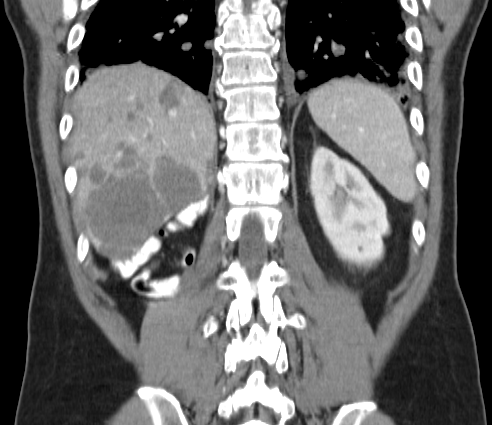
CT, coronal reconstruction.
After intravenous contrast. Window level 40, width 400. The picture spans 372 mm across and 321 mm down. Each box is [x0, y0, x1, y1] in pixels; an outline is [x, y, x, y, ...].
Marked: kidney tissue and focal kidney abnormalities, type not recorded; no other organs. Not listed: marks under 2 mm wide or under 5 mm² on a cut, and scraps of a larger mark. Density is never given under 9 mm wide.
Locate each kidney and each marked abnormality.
There is no right kidney. The left renal parenchyma is at [309, 144, 391, 268].
Left renal focal lesion, at [358, 245, 363, 252]; under 5 mm on this cut.